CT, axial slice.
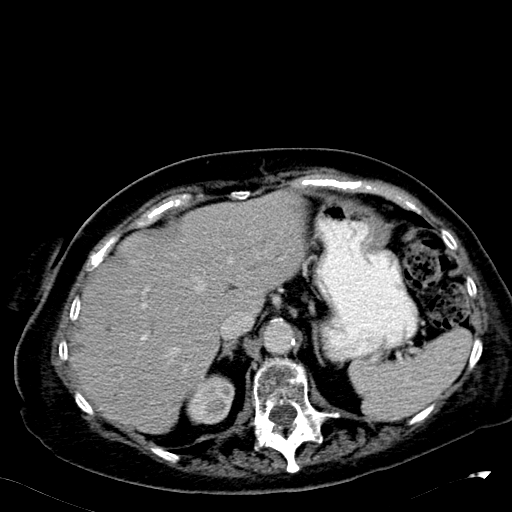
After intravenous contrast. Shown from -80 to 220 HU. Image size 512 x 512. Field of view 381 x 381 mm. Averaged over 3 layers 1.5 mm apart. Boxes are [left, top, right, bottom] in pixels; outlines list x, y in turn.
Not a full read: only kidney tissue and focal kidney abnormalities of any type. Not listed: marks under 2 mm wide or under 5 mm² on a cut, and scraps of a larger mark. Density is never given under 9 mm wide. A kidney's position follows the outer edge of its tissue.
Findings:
The right renal parenchyma is at [185, 374, 236, 426]; the slice crosses its upper pole. No left kidney on this image.
No abnormality is recorded in the right kidney on this cut.